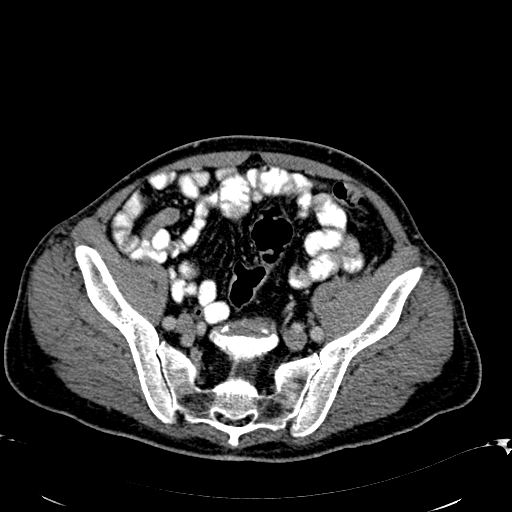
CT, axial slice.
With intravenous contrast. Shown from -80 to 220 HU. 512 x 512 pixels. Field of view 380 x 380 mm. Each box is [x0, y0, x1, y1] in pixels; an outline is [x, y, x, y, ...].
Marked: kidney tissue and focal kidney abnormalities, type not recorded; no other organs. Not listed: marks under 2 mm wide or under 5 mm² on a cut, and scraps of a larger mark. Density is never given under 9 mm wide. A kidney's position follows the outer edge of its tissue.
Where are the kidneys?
This slice is roughly 3 cm below the level of the kidneys and shows no kidney.
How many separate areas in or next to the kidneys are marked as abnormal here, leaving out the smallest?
None.